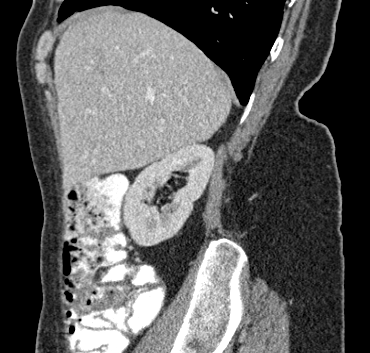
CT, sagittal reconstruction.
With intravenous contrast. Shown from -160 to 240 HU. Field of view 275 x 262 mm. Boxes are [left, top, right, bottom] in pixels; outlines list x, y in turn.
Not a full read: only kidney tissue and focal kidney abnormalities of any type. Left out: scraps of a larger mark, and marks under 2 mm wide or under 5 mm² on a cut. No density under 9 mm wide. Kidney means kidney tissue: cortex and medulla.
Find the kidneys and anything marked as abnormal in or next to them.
Right kidney tissue: outline [193, 144, 200, 144, 202, 146, 209, 147, 212, 150, 215, 157, 215, 164, 212, 173, 209, 177, 207, 186, 204, 190, 204, 193, 194, 202, 193, 209, 190, 212, 182, 228, 176, 235, 159, 244, 139, 245, 132, 238, 126, 221, 124, 219, 124, 214, 126, 212, 126, 196, 130, 192, 132, 184, 139, 173, 148, 166, 158, 162, 166, 156, 173, 153, 174, 151, 183, 149, 186, 146, 191, 146].
No focal lesion is recorded in the right kidney on this cut.